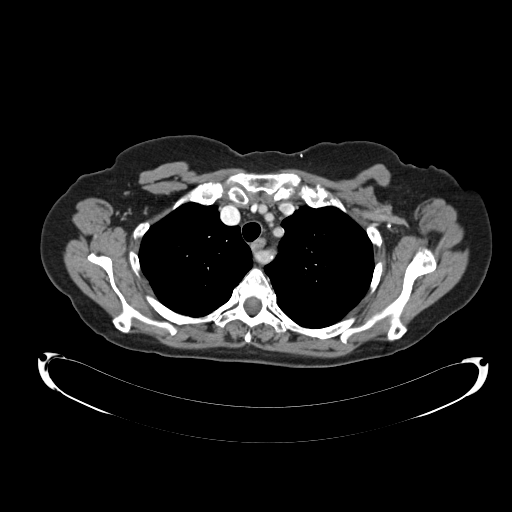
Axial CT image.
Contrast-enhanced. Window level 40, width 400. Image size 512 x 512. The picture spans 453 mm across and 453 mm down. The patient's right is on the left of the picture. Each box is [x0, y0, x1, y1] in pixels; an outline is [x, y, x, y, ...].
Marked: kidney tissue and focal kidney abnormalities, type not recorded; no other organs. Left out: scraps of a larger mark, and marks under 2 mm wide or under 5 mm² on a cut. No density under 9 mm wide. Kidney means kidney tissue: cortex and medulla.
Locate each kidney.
No kidney is on this slice, which lies roughly 22 cm above the level of the kidneys.
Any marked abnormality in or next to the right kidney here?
No.
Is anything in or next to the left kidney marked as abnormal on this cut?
No.